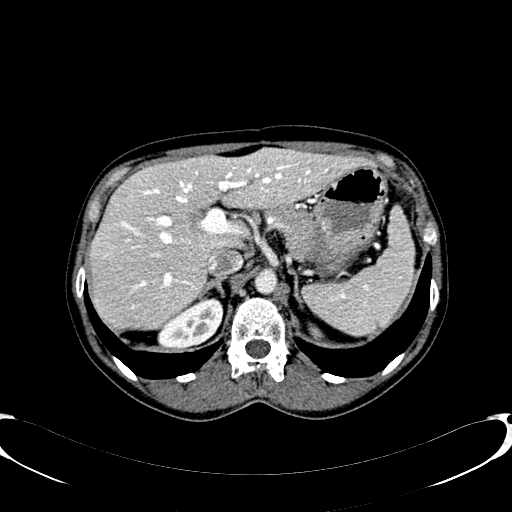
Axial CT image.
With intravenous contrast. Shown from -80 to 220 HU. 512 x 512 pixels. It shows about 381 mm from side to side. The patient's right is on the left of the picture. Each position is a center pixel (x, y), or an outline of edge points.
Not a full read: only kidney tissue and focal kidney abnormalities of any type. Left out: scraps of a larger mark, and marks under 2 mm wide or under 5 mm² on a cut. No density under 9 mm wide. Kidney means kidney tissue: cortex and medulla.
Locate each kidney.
Right kidney tissue: outline (210, 300) (218, 301) (222, 306) (223, 318) (219, 327) (216, 329) (214, 335) (210, 339) (208, 339) (202, 344) (192, 345) (188, 348) (168, 348) (160, 344) (159, 335) (163, 331) (164, 327) (167, 326) (169, 321) (179, 316) (185, 310) (191, 308) (194, 305) (197, 305) (199, 302), cut through its upper pole. The left renal parenchyma is at center (315, 331).
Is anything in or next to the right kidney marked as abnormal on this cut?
No. No focal abnormality is recorded in the right kidney on this cut.
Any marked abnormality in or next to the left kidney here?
No. No focal abnormality is marked in the left kidney on this image.